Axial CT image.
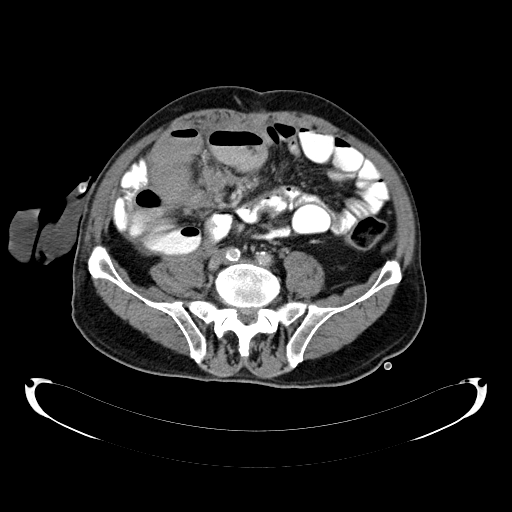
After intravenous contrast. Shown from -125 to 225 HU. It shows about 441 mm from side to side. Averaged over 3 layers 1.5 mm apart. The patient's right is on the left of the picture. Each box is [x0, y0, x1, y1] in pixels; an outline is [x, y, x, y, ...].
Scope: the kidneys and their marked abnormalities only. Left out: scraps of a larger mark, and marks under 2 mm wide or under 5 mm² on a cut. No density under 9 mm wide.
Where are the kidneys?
No kidney is on this slice, which lies less than 3 cm below the level of the kidneys.
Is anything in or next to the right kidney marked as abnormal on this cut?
No.
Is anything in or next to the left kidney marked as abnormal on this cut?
No.